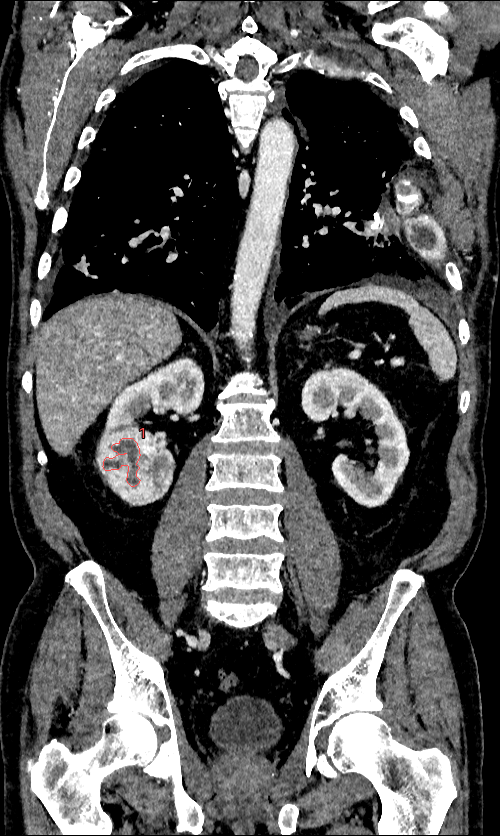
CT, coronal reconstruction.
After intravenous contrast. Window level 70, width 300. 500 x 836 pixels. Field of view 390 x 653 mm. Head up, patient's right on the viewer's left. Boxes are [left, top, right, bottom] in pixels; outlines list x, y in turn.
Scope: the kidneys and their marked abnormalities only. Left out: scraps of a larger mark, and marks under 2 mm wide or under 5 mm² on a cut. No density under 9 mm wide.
Right kidney tissue: [95, 358, 206, 508]. Left kidney tissue: [300, 367, 411, 510].
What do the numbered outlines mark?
1. Focal abnormality of the right kidney, lateral lower pole, 36 x 29 mm, attenuation near 40 HU, hypodense to the adjacent parenchyma (150 HU).
Marked but not outlined on the picture:
The right kidney has a focal abnormality of 10 x 4 mm, at [153, 462, 168, 470].